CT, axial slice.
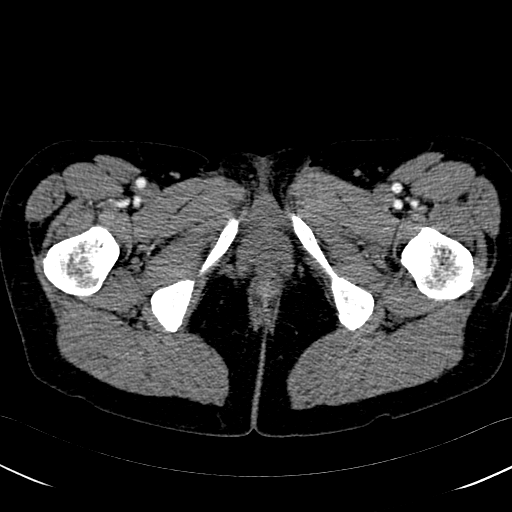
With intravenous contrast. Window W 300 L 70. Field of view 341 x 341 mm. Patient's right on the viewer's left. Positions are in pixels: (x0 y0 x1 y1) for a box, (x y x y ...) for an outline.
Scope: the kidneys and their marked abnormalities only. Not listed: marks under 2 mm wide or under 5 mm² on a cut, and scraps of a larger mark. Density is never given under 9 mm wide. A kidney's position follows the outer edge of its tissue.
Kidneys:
This slice is roughly 23 cm below the level of the kidneys and shows no kidney.